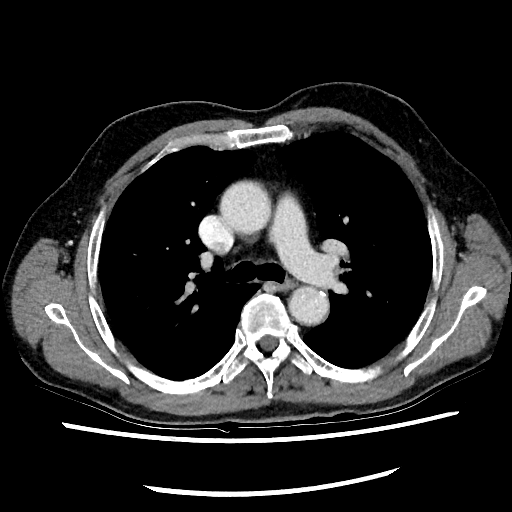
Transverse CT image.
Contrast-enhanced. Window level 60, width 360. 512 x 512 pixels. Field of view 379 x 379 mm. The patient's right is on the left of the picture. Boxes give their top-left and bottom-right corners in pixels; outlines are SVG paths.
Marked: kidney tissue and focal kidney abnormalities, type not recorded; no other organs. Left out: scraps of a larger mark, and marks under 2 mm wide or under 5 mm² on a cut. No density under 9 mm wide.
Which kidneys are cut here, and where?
No kidney is on this slice, which lies about 18 cm above the level of the kidneys.
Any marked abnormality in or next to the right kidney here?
No.
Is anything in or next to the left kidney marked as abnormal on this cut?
No.